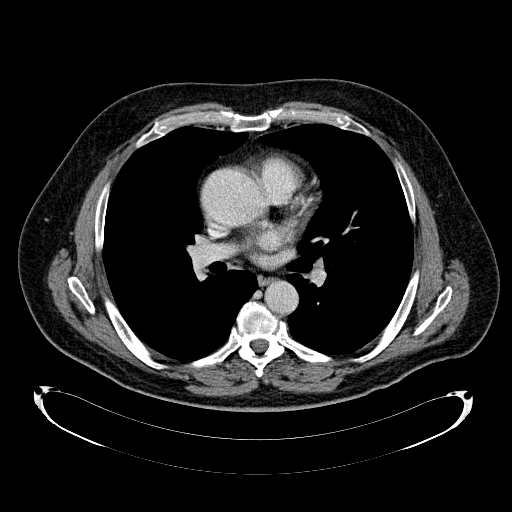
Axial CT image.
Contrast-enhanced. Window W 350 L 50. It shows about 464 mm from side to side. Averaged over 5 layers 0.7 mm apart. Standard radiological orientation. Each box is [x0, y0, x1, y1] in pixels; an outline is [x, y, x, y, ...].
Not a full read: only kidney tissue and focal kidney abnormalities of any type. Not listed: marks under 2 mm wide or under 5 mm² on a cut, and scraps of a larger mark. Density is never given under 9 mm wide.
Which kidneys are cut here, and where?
The slice lies above the level of the kidneys, by about 15 cm; no kidney tissue is cut.
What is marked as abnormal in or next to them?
None.